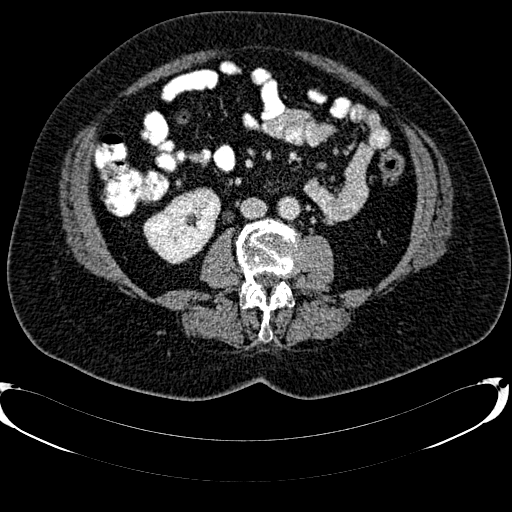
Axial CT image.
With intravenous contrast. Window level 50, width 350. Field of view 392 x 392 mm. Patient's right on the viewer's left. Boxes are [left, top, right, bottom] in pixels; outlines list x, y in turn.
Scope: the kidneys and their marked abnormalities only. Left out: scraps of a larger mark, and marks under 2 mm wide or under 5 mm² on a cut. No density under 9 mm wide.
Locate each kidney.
Right kidney [144, 186, 223, 265]; the slice crosses its lower third. This cut lies at the very end of the left kidney.
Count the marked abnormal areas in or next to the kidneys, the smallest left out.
None to list on this cut.